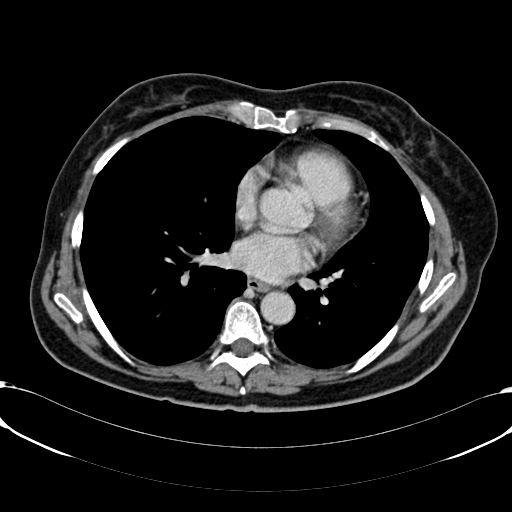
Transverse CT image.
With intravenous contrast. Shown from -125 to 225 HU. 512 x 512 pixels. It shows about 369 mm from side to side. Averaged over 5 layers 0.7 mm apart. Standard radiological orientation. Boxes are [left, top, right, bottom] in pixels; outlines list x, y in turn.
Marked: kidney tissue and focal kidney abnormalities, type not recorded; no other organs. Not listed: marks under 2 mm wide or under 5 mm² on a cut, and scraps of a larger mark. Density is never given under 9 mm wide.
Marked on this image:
This slice is about 11 cm above the level of the kidneys and shows no kidney.